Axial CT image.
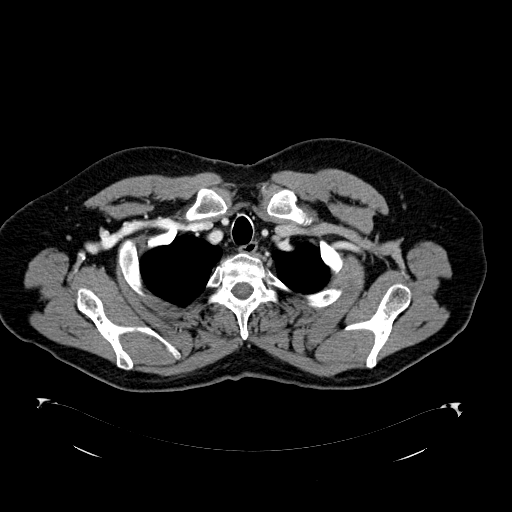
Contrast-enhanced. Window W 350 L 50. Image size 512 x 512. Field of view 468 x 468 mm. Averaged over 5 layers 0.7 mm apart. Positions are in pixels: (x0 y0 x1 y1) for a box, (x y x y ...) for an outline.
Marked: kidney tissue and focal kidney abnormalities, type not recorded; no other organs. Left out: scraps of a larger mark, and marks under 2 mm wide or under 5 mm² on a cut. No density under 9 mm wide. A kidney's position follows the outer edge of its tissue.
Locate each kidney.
This slice is roughly 24 cm above the level of the kidneys and shows no kidney.
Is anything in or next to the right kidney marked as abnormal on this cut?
No.
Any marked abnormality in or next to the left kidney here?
No.